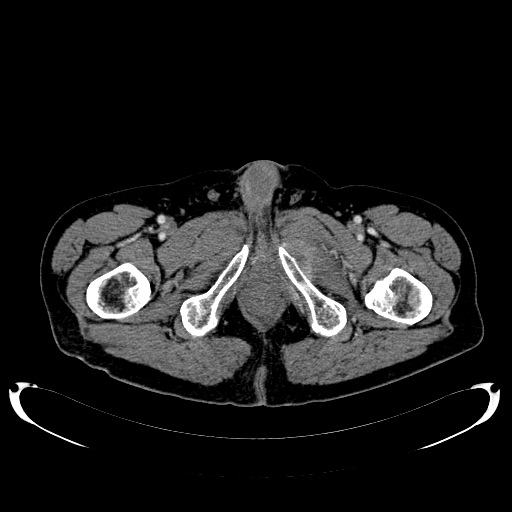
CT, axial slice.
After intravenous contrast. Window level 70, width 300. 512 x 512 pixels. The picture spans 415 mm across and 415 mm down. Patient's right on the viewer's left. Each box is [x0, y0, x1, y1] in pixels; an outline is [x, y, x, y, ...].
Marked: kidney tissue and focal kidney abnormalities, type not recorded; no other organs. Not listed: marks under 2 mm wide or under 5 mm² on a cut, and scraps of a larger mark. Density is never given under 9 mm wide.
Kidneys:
This slice is roughly 23 cm below the level of the kidneys and shows no kidney.